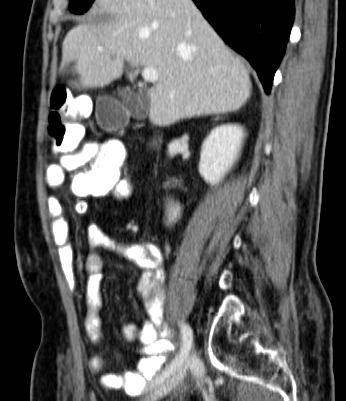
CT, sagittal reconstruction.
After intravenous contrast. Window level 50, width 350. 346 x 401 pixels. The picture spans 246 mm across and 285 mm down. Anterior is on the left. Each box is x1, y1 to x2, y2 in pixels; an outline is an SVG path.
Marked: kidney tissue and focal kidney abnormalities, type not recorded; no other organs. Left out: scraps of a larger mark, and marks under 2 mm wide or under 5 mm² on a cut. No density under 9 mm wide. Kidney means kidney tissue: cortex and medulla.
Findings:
Right kidney tissue: in two parts, x1=165 y1=202 x2=183 y2=224 and outline M225 124L239 125L243 128L244 136L241 155L225 175L219 178L215 183L210 184L206 181L199 171L202 146L206 139L217 127Z.
No focal lesion is recorded in the right kidney on this cut.